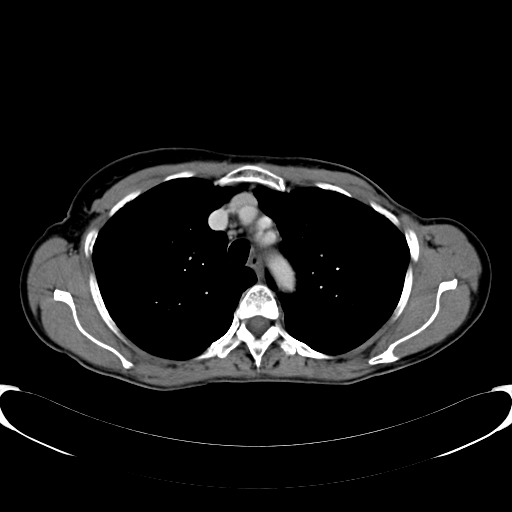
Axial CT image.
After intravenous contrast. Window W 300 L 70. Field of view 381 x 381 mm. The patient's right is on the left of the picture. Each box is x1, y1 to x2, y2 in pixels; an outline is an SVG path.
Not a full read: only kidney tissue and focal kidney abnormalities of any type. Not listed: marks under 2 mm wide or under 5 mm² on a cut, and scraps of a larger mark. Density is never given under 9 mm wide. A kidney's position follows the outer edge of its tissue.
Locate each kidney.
No kidney is on this slice, which lies roughly 18 cm above the level of the kidneys.
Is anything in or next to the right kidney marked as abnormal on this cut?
No.
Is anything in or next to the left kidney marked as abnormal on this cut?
No.